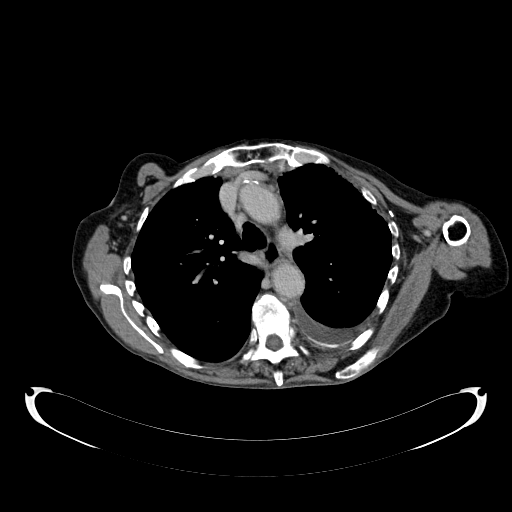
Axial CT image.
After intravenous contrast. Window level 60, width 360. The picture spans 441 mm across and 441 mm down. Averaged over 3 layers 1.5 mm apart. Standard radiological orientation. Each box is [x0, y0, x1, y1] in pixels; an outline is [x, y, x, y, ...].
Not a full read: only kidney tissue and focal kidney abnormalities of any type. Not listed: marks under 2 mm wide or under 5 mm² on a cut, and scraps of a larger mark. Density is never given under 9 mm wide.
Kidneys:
No kidney is on this slice, which lies about 15 cm above the level of the kidneys.